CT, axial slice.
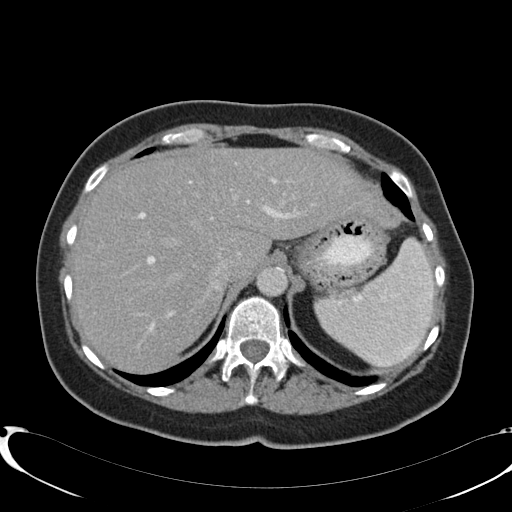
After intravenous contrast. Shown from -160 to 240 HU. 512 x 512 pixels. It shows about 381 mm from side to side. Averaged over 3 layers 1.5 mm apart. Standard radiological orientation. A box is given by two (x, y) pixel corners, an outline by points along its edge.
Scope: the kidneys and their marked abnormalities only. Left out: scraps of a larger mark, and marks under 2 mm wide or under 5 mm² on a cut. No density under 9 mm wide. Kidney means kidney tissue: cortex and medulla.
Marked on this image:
This slice is less than 3 cm above the level of the kidneys and shows no kidney.